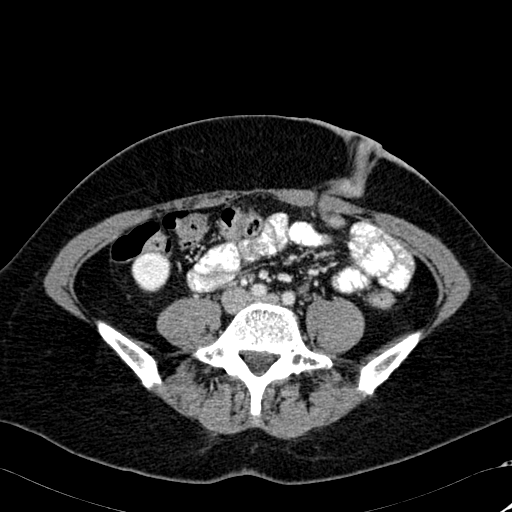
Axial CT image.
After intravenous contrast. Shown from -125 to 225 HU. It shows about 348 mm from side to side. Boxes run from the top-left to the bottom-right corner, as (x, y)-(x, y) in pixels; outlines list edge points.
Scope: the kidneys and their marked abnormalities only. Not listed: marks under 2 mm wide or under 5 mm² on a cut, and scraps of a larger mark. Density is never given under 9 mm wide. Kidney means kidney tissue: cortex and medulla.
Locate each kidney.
Right kidney (130, 251)-(172, 293); the slice crosses its lower pole. No left kidney on this image.
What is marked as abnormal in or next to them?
The right kidney shows no marked lesion here.